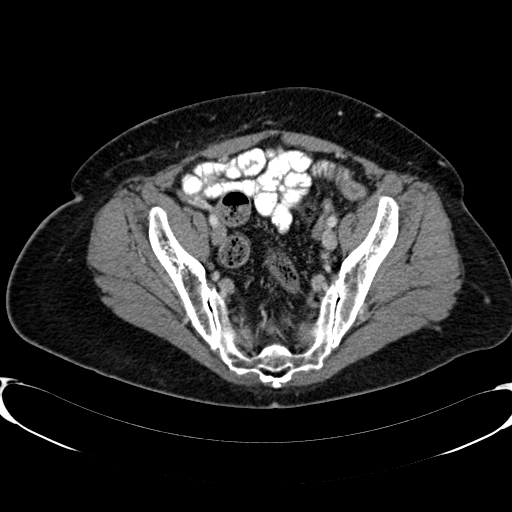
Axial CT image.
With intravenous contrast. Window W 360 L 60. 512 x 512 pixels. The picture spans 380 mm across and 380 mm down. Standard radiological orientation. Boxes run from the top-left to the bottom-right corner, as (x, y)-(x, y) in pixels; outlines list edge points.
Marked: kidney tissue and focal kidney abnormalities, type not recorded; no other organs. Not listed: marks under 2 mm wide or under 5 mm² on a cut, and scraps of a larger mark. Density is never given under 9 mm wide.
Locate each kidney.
No kidney is on this slice, which lies roughly 11 cm below the level of the kidneys.
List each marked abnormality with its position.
None.